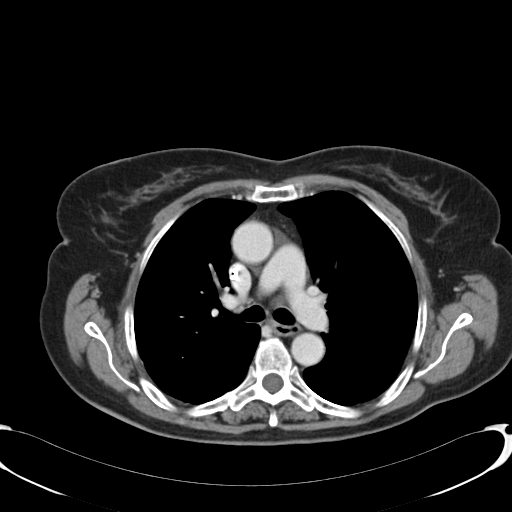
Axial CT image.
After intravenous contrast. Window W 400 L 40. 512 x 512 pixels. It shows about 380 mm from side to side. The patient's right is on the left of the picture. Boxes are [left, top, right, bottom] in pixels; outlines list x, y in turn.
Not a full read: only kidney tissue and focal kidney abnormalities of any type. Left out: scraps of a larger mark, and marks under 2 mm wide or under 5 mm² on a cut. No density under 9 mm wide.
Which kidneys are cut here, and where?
The slice lies above the level of the kidneys, by about 16 cm; no kidney tissue is cut.
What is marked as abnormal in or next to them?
None.